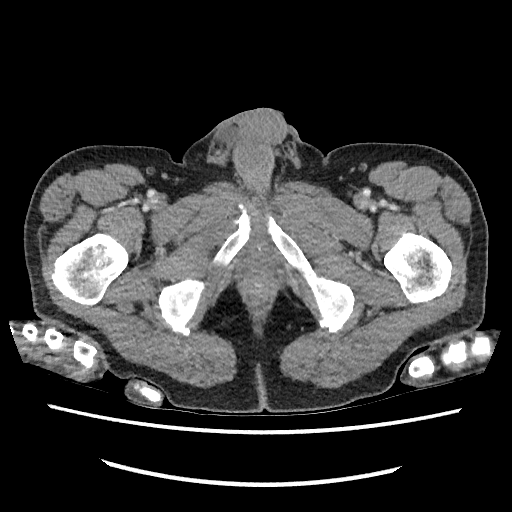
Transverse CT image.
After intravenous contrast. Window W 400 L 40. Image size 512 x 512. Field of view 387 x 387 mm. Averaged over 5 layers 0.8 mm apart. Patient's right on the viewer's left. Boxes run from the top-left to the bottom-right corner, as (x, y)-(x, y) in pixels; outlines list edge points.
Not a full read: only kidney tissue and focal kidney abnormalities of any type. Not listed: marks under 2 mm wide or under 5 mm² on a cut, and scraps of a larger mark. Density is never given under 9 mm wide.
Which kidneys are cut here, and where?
This slice is roughly 23 cm below the level of the kidney and shows no kidney.
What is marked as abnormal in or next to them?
None.